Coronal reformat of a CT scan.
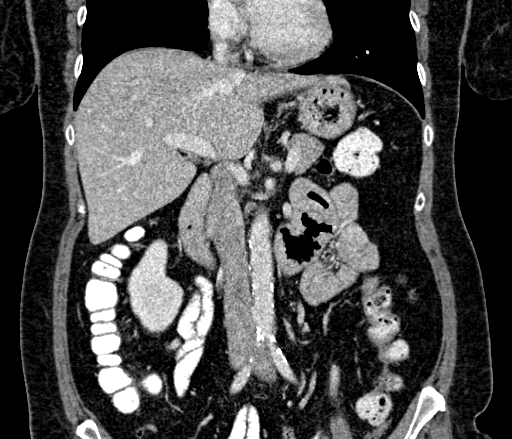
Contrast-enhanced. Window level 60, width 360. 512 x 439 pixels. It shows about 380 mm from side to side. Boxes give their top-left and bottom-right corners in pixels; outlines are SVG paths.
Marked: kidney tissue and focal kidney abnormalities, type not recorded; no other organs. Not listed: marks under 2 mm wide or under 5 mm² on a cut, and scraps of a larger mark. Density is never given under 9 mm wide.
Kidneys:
The right renal parenchyma is at x1=125 y1=238 x2=186 y2=336. No left kidney on this image.
No focal abnormality is marked in the right kidney on this image.